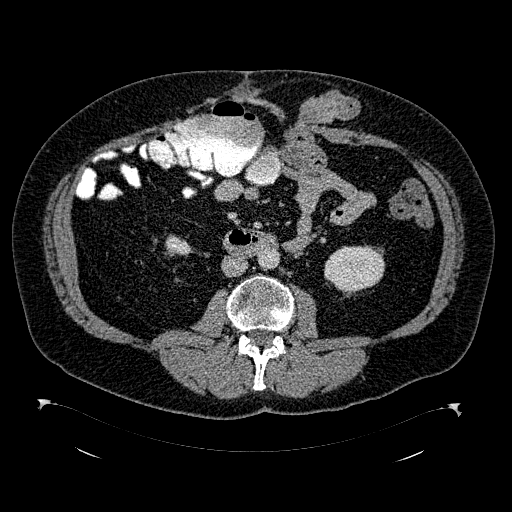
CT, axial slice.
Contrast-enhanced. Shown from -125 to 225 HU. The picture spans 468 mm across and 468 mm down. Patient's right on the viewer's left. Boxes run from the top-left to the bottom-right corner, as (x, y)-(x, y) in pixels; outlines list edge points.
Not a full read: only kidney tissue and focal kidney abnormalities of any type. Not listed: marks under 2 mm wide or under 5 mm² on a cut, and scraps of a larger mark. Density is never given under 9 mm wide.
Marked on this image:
Right kidney tissue: outline (170, 237) (176, 237) (182, 239) (190, 247) (190, 253) (188, 255) (170, 254) (166, 246) (166, 240), cut through its lower third. Left kidney tissue: outline (349, 246) (371, 247) (378, 252) (384, 260) (386, 269) (384, 275) (376, 283) (366, 289) (359, 291) (337, 290) (324, 276) (323, 268) (330, 255) (338, 249); the slice crosses its lower third.
No focal abnormality is marked in either kidney on this image.